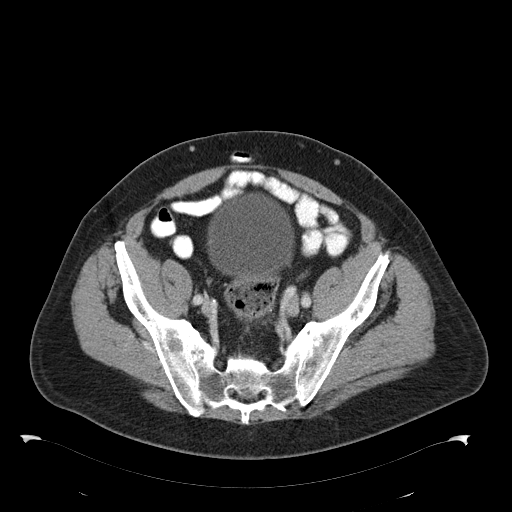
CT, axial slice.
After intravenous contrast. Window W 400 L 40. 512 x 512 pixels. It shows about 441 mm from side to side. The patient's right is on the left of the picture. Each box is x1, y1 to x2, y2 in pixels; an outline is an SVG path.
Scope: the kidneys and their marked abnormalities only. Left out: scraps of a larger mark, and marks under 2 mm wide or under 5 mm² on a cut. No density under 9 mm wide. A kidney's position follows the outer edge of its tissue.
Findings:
The slice lies below the level of the kidneys, by roughly 12 cm; no kidney tissue is cut.